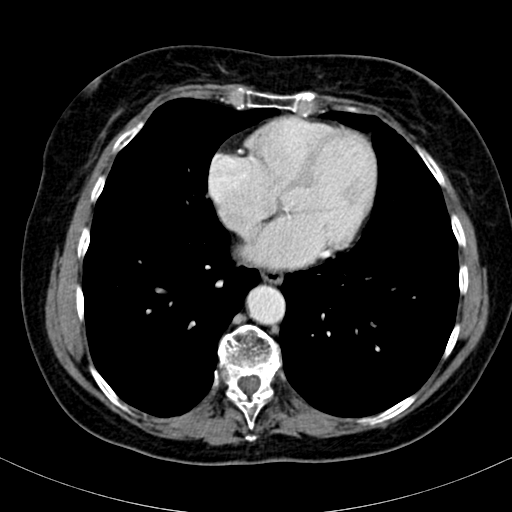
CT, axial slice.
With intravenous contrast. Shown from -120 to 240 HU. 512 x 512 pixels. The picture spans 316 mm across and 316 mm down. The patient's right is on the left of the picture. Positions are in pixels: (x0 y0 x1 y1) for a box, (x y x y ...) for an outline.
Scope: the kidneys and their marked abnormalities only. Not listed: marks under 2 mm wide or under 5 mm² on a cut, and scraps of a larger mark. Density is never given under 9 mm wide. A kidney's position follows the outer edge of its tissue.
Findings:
The slice lies above the level of the kidneys, by roughly 3 cm; no kidney tissue is cut.